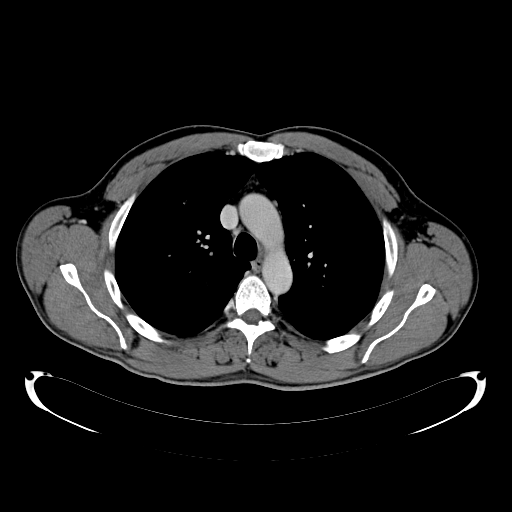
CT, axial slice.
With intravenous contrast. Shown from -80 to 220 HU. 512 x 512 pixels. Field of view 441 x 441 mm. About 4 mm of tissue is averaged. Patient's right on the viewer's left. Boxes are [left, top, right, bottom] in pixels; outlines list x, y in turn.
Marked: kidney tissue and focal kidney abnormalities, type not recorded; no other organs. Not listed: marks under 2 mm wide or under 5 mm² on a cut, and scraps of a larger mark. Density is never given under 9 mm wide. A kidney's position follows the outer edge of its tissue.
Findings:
The slice lies above the level of the kidneys, by about 21 cm; no kidney tissue is cut.